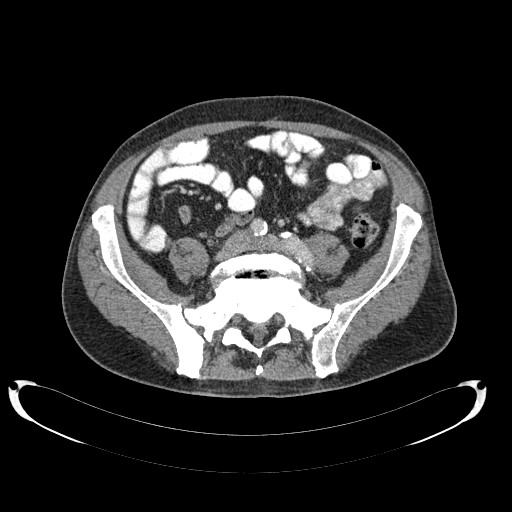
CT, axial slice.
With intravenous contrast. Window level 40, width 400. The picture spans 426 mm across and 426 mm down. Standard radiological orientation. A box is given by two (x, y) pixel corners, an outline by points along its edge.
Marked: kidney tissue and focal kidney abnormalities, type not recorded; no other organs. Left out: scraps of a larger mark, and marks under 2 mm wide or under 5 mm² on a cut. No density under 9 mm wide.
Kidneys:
This slice is roughly 5 cm below the level of the kidneys and shows no kidney.